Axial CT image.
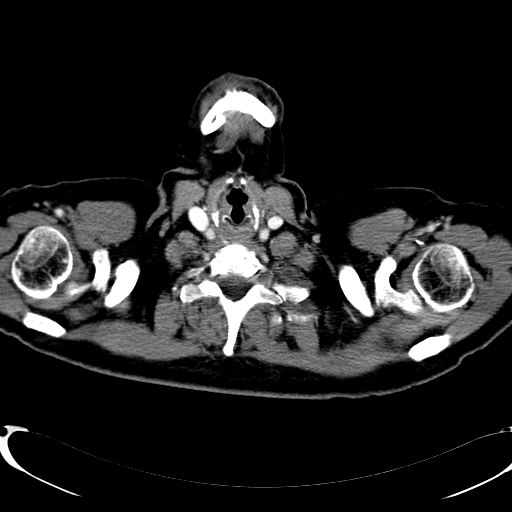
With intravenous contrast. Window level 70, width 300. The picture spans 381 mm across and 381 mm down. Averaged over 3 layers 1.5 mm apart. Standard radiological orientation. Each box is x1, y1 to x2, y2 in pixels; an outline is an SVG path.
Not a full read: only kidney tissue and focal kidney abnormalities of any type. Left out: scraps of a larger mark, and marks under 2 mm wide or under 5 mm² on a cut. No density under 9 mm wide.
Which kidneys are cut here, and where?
The slice lies above the level of the kidneys, by roughly 27 cm; no kidney tissue is cut.
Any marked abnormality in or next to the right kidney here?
No.
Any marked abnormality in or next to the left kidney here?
No.